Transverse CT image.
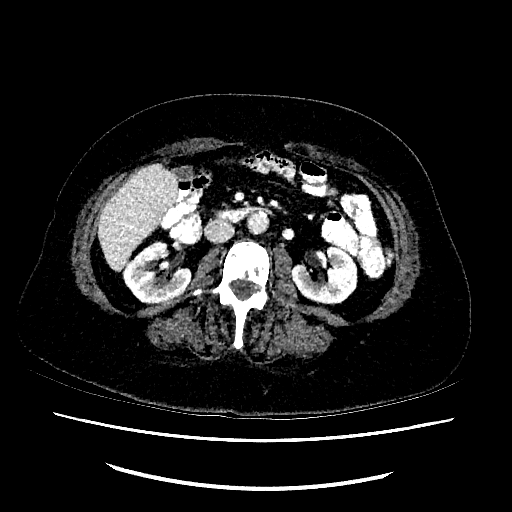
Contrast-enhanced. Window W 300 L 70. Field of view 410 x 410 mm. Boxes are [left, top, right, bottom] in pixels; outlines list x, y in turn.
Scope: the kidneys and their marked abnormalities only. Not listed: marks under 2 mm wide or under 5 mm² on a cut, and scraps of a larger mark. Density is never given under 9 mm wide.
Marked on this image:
The right renal parenchyma is at [122, 240, 193, 305], at the level of its interpolar region. The left renal parenchyma is at [290, 246, 360, 306], cut through its interpolar region.
No focal abnormality is marked in the left kidney on this image.